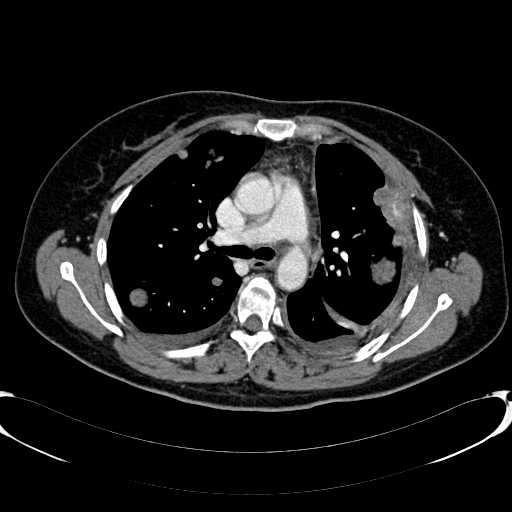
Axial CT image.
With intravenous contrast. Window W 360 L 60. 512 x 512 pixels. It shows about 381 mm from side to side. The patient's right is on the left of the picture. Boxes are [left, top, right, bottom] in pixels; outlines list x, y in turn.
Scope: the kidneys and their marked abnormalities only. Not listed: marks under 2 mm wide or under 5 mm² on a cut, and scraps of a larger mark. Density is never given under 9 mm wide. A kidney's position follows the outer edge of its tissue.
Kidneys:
The slice lies above the level of the kidneys, by roughly 13 cm; no kidney tissue is cut.